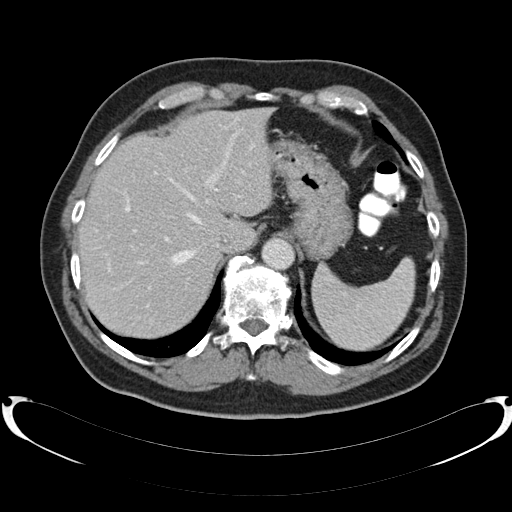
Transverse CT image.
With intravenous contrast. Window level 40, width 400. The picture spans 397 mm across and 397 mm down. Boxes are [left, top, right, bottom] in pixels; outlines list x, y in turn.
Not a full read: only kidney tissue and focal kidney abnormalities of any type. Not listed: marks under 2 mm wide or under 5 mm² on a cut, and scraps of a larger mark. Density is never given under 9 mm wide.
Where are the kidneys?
This slice is about 4 cm above the level of the kidneys and shows no kidney.
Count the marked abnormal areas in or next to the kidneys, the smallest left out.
None.